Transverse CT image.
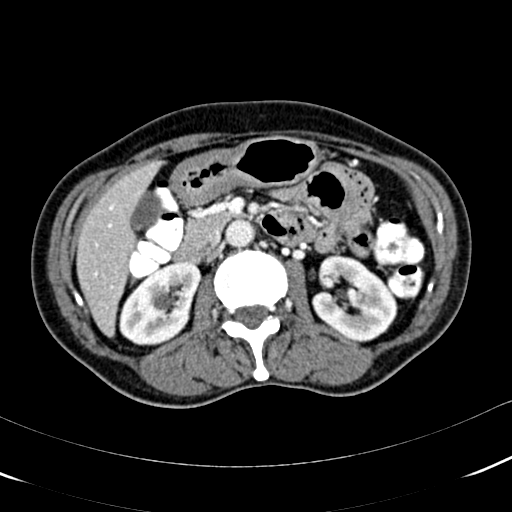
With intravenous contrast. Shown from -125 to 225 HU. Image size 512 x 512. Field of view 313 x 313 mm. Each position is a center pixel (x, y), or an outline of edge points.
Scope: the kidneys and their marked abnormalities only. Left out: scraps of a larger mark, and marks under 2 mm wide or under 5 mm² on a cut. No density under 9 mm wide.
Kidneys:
Right kidney tissue: outline (182, 262) (192, 263) (199, 269) (200, 272) (200, 282) (191, 300) (189, 319) (184, 327) (178, 333) (166, 341) (156, 344) (138, 344) (133, 342) (123, 332) (120, 332) (120, 315) (125, 303) (130, 298) (130, 296) (145, 281) (156, 273) (156, 271) (164, 269) (164, 267). Left kidney tissue: outline (337, 255) (340, 257) (353, 258) (354, 260) (357, 260) (358, 262) (365, 265) (374, 275) (378, 276) (383, 281) (386, 287) (388, 288) (389, 292) (393, 294) (394, 300) (396, 301) (396, 317) (394, 318) (394, 321) (391, 323) (391, 326) (385, 330) (383, 334) (379, 335) (376, 339) (367, 340) (366, 342) (357, 342) (356, 340) (348, 339) (339, 330) (329, 326) (328, 324) (322, 321) (321, 318) (317, 316) (316, 310) (312, 306) (312, 299) (316, 294) (329, 293) (334, 298) (335, 302) (339, 304) (339, 307) (344, 309) (349, 316) (356, 316) (360, 313) (358, 304) (362, 303) (362, 300) (358, 294) (357, 289) (354, 286) (350, 285) (343, 278) (337, 278) (333, 276) (325, 276) (324, 278) (321, 278) (322, 263) (325, 262) (327, 258) (336, 257).
[{"finding": "lesion", "kidney": "right", "size": "11 x 11 mm", "density": "average density 25 HU, hypodense to the adjacent parenchyma (160 HU)", "location": "center (162, 301)"}]
No lesion is recorded in the left kidney on this cut.